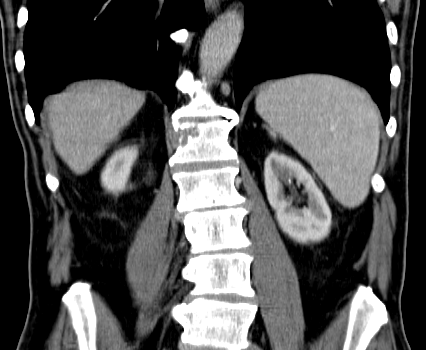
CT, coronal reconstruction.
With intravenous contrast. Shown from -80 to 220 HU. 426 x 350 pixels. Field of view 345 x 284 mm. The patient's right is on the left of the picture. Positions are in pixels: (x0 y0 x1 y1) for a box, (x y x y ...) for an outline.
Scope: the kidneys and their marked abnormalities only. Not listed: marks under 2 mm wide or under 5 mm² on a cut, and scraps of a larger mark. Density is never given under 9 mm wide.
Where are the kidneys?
Right kidney tissue: outline (131 143 136 143 140 147 137 151 135 163 130 176 126 184 121 189 118 189 116 191 109 189 103 183 103 172 111 152 112 150 120 146). Left kidney tissue: outline (273 150 282 152 294 159 297 159 309 172 317 186 325 196 325 199 330 207 332 225 329 235 321 241 314 243 302 243 296 241 289 237 287 234 285 234 278 225 276 214 268 202 264 184 264 162 269 152).
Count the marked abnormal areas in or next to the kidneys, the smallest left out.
Two.
Right renal abnormality, at (146 173 155 183); only its edge is cut here.
Left renal abnormality, at (271 159 275 165); smaller than 5 mm in this plane.